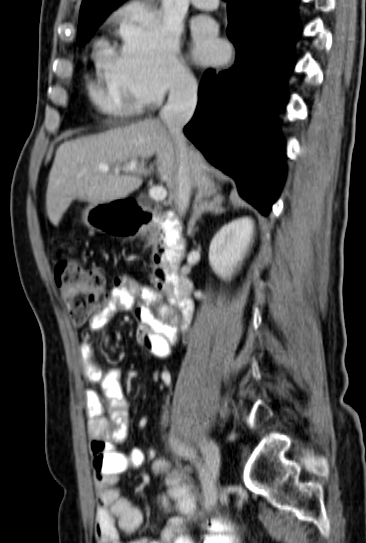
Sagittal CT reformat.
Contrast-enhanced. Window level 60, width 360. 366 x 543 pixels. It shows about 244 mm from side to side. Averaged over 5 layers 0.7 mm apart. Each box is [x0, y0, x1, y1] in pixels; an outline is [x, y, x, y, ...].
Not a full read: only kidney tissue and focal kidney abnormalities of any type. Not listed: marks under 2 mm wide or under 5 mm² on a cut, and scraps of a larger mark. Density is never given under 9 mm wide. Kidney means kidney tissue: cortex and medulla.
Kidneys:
Right kidney tissue: outline [243, 217, 251, 218, 255, 225, 255, 233, 253, 236, 252, 244, 234, 276, 232, 278, 222, 278, 213, 270, 210, 264, 211, 242, 216, 234, 223, 227, 236, 219].
The right kidney shows no marked abnormality here.